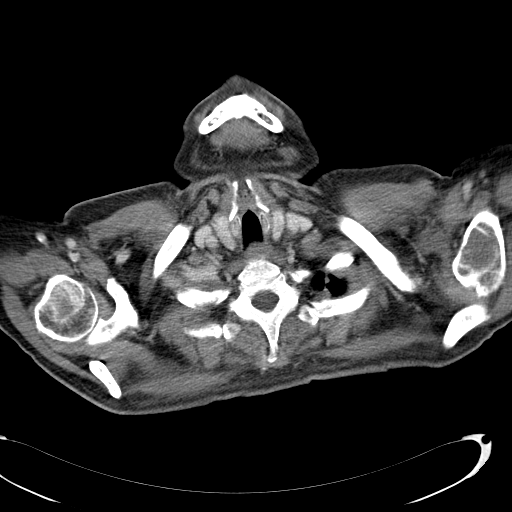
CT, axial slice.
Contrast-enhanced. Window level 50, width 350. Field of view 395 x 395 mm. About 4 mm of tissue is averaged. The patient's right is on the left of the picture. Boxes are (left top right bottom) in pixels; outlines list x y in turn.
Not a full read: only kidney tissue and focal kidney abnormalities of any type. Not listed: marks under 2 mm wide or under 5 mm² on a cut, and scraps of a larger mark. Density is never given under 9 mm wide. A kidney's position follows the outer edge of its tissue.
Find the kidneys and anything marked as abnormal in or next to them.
This slice is roughly 25 cm above the level of the kidneys and shows no kidney.